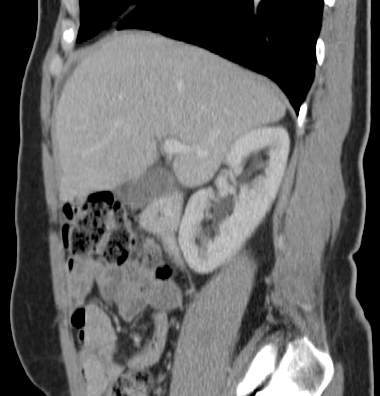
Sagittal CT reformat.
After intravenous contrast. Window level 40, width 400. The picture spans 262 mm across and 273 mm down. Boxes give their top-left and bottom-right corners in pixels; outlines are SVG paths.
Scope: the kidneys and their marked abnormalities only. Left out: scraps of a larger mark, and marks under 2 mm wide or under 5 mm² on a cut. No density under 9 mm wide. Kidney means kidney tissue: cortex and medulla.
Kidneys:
Right kidney tissue: in two parts, outline M262 127L282 128L287 131L289 137L288 156L276 195L266 213L249 234L246 241L237 250V252L230 256L219 267L211 270L206 274H201L191 268L179 244V231L181 226V220L187 209L188 202L194 192L201 189H205L209 192L208 195L210 199V206L208 210L205 211L203 214V221L201 224L202 231L200 236L196 238L197 244L200 247H201L204 244L209 243L219 234L220 224L226 218L232 215L241 196L240 190L252 184L255 178L265 170L266 162L269 158L266 154L267 152L264 150H257L255 152L257 154L249 155L246 159V163L241 168H231L228 164V155L231 152L238 138L241 135Z and x1=215 y1=172 x2=233 y2=194.
No focal abnormality is marked in the right kidney on this image.